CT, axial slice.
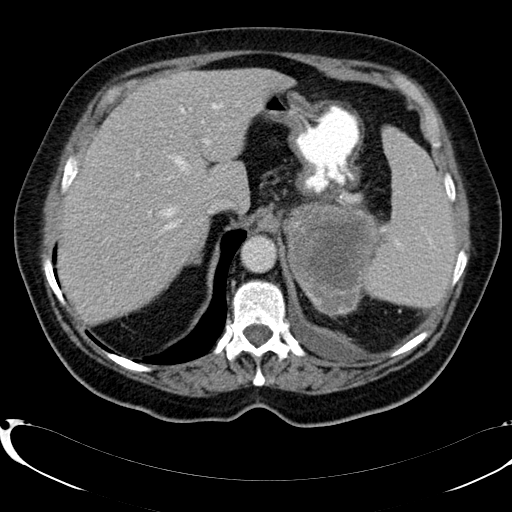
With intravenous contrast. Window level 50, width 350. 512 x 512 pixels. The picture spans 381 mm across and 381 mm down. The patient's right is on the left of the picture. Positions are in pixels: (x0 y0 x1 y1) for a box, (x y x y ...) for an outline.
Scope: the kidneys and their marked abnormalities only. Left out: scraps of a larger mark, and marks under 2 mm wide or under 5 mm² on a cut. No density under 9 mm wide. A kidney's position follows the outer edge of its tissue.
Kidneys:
The right kidney ends at about this level. No left kidney tissue is outlined on this cut, only the mass.
| Finding and side | Description | Size on this cut | Attenuation | Position |
|---|---|---|---|---|
| mass next to the left kidney | more likely arising from the adrenal gland than from the kidney | 8.5 x 7.0 cm | average density 40 HU | outline (313 205 332 205 360 211 371 217 374 221 374 240 362 274 359 301 353 309 345 314 333 315 326 313 318 308 299 283 296 274 290 264 290 217 295 211) |